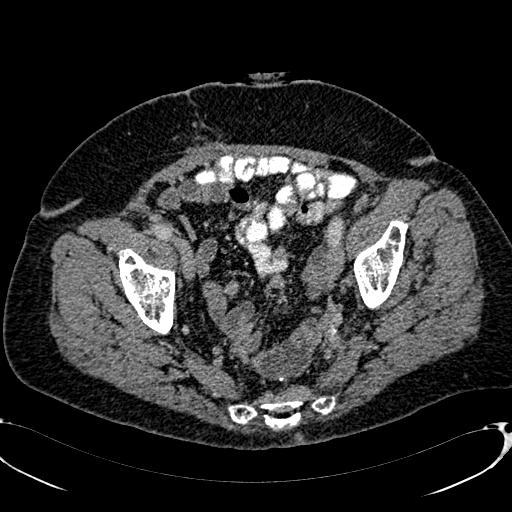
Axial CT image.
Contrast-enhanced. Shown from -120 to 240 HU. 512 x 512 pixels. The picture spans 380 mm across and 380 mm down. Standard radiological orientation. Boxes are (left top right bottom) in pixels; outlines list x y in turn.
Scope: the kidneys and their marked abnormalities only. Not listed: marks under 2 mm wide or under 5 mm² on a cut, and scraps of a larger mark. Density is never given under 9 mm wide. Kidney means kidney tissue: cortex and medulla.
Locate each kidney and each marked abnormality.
The slice lies below the level of the kidneys, by about 9 cm; no kidney tissue is cut.